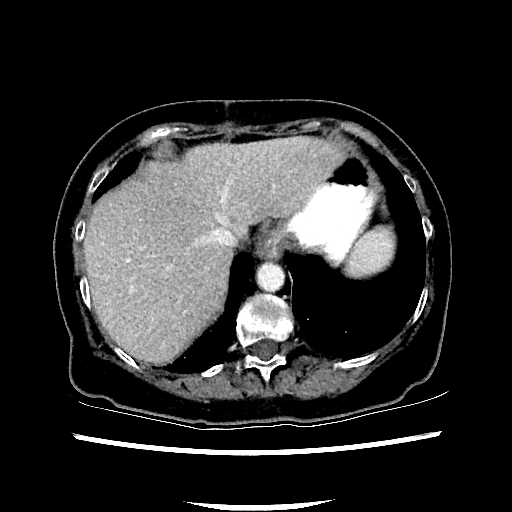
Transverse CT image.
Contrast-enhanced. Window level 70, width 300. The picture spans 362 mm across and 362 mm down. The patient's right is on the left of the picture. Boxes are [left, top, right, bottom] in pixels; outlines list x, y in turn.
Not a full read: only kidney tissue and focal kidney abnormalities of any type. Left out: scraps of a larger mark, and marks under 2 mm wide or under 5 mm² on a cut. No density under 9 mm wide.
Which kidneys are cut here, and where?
The slice lies above the level of the kidneys, by roughly 4 cm; no kidney tissue is cut.
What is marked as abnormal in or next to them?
None.